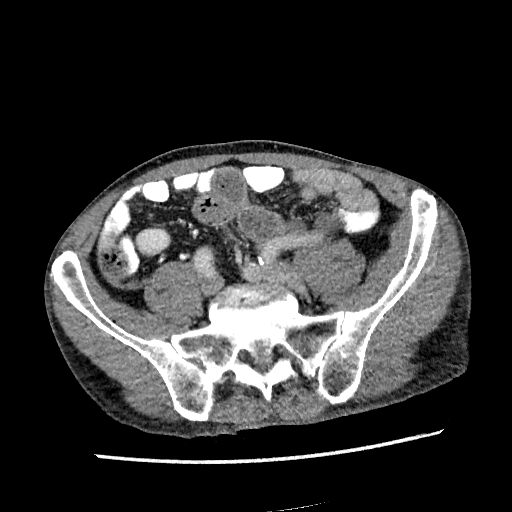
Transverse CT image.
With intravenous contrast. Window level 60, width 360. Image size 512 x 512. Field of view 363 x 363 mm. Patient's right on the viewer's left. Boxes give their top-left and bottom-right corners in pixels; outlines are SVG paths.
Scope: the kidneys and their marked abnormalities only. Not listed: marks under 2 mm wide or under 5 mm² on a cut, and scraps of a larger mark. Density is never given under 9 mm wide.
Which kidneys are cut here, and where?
This slice is roughly 5 cm below the level of the kidneys and shows no kidney.
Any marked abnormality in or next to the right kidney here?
No.
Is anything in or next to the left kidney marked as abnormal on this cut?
No.